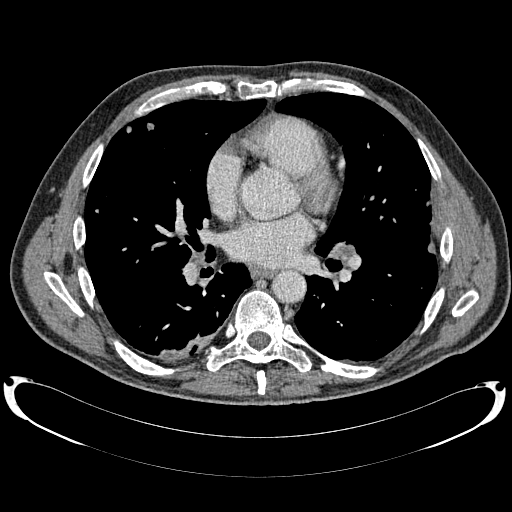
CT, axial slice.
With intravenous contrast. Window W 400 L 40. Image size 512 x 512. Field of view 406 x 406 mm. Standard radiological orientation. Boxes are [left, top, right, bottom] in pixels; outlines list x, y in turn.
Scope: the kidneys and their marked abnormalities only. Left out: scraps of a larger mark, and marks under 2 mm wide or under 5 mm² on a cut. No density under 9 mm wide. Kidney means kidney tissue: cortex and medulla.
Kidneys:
No kidney is on this slice, which lies about 12 cm above the level of the kidneys.